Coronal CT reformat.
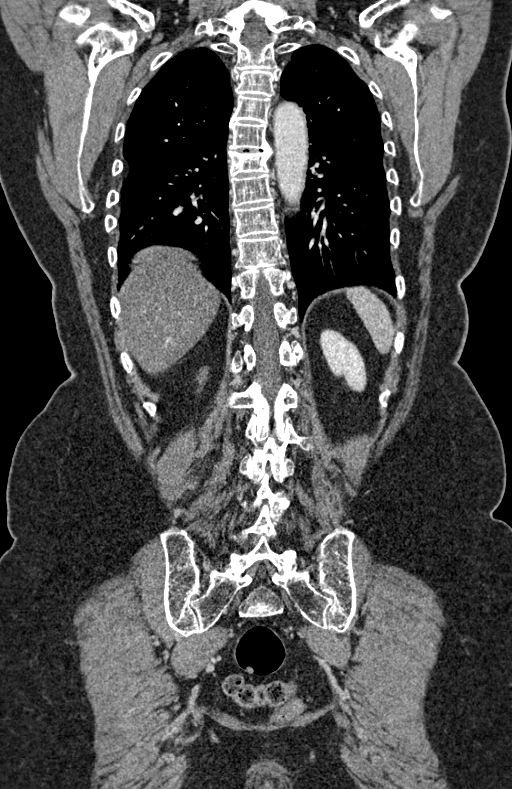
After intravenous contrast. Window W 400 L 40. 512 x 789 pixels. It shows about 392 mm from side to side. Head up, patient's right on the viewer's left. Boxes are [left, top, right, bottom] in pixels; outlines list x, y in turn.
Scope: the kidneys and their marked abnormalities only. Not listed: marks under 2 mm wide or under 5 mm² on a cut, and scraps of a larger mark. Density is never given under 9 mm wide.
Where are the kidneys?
The right kidney is not seen on this cut. The left renal parenchyma is at [319, 328, 367, 392].
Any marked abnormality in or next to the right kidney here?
No.
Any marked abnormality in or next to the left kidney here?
No. No focal lesion is recorded in the left kidney on this cut.